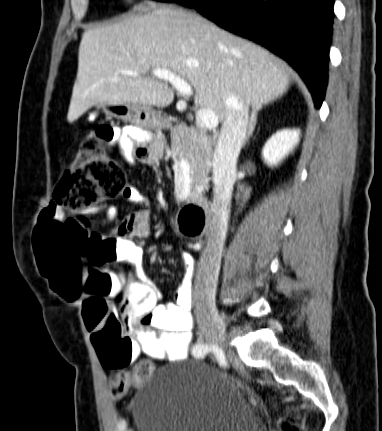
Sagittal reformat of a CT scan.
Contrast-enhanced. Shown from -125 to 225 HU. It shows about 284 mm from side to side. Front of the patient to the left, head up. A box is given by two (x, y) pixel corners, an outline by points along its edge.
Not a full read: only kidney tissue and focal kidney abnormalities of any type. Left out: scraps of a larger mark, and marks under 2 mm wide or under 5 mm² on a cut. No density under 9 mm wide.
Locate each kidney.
Right kidney (261, 126)-(302, 167).
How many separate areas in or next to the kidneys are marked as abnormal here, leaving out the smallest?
None.
No focal abnormality is marked in the right kidney on this image.